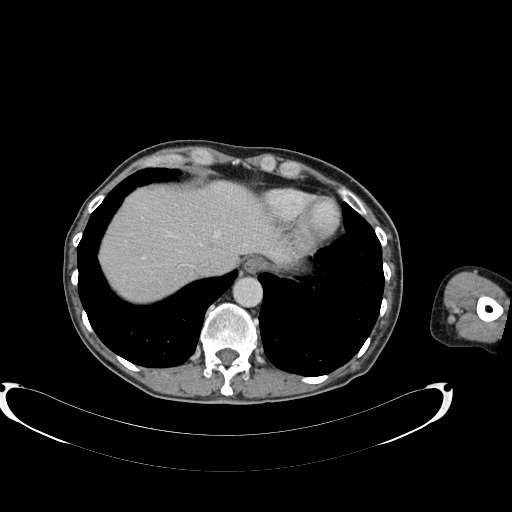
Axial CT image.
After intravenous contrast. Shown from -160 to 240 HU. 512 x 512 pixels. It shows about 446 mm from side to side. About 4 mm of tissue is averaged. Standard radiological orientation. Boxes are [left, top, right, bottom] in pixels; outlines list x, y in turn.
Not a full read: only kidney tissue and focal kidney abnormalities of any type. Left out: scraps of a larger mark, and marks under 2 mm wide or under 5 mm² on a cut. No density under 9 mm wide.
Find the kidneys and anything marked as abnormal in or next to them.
This slice is about 3 cm above the level of the kidneys and shows no kidney.